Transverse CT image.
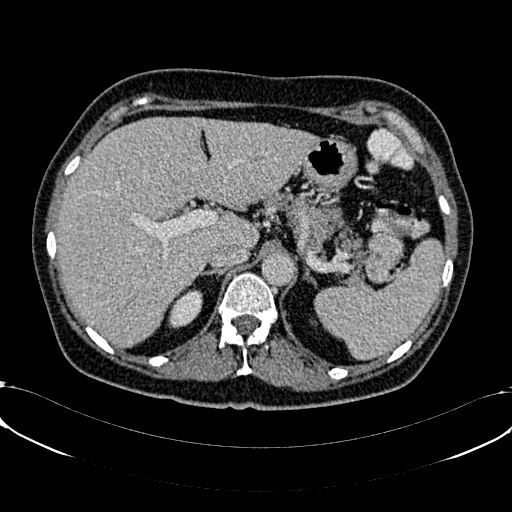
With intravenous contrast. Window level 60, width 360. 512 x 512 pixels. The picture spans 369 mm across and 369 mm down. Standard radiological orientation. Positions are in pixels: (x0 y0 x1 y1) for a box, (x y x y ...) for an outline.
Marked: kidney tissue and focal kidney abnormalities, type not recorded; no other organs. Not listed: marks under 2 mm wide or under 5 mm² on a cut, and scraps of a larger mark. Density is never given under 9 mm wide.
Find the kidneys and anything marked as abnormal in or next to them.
The right renal parenchyma is at (167 288 204 329), at the level of its upper pole. This cut lies at the very end of the left kidney.
The right kidney shows no marked focal lesion here.